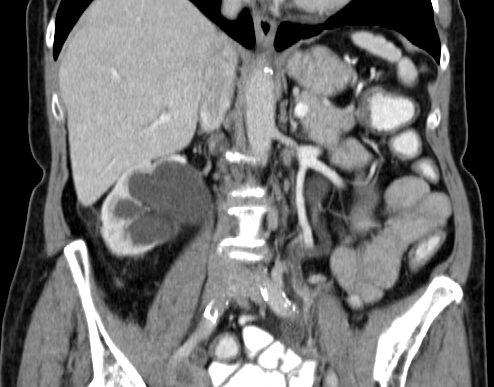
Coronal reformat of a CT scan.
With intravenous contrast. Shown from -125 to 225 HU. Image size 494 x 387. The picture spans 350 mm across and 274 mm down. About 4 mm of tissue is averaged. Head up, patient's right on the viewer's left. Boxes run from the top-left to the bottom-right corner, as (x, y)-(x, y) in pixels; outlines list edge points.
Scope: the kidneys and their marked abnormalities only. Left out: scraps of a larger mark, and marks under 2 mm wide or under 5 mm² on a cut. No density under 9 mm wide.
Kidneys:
Right kidney tissue: outline (140, 163) (148, 163) (151, 165) (152, 172) (149, 177) (143, 175) (136, 176) (128, 182) (130, 185) (130, 196) (127, 199) (122, 200) (118, 203) (119, 206) (116, 209) (116, 216) (118, 218) (126, 218) (130, 221) (124, 224) (127, 229) (128, 237) (132, 241) (138, 245) (145, 245) (148, 243) (155, 244) (153, 248) (142, 254) (137, 254) (134, 256) (121, 255) (112, 252) (107, 247) (107, 241) (102, 234) (102, 225) (100, 218) (101, 210) (117, 180) (135, 165). Left kidney tissue: outline (358, 178) (363, 178) (367, 180) (374, 189) (373, 195) (374, 201) (373, 220) (374, 222) (373, 226) (366, 232) (356, 232) (350, 222) (353, 209) (358, 202) (357, 195).
No focal lesion is recorded in either kidney on this cut.